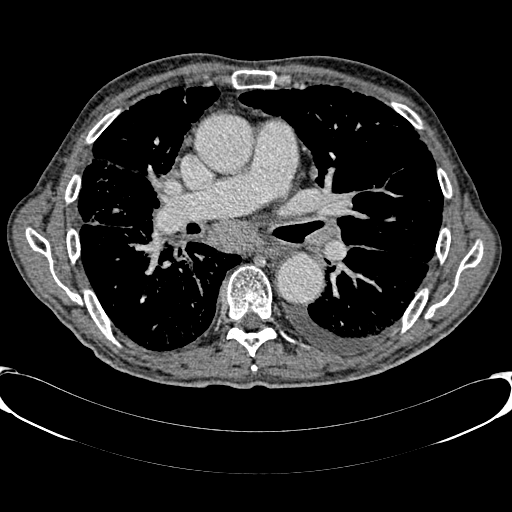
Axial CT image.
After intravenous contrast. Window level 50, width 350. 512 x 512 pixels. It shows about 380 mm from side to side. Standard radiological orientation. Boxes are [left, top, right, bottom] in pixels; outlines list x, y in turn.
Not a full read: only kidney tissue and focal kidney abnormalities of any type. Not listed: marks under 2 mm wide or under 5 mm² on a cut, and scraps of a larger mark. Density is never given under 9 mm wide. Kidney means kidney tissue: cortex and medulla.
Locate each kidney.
The slice lies above the level of the kidneys, by about 14 cm; no kidney tissue is cut.
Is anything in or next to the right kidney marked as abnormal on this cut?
No.
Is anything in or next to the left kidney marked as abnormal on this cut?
No.